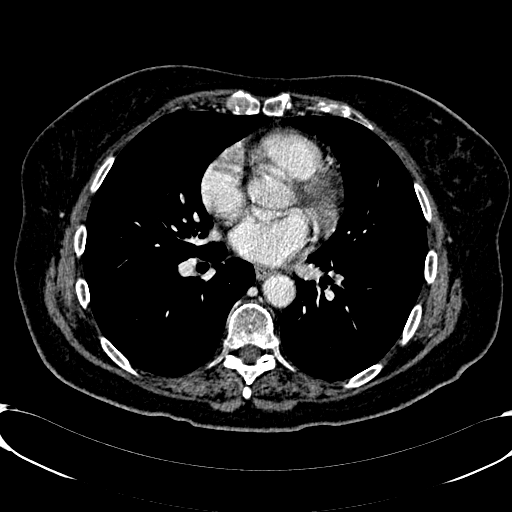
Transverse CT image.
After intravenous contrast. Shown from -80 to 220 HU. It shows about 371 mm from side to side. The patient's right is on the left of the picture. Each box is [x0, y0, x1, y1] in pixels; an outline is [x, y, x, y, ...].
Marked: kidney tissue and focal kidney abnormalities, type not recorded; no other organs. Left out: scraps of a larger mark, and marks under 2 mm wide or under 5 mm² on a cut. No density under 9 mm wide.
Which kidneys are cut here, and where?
The slice lies above the level of the kidneys, by about 9 cm; no kidney tissue is cut.
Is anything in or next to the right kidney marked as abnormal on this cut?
No.
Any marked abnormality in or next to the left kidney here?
No.